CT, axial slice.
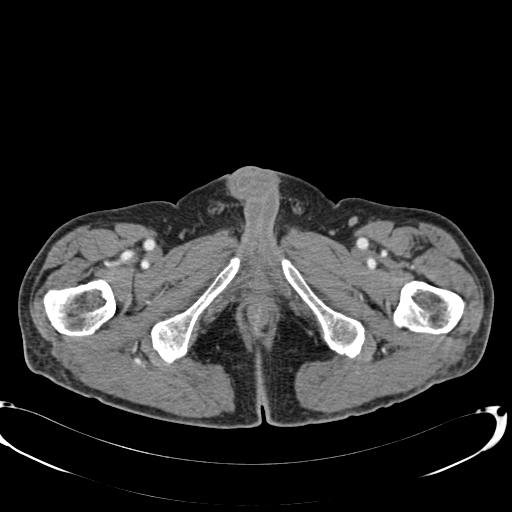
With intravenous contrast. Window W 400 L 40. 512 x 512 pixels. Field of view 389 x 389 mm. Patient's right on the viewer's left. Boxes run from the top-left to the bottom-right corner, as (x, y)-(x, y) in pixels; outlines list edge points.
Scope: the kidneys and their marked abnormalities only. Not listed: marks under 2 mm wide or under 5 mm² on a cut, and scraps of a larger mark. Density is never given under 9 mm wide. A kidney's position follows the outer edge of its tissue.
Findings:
No kidney is on this slice, which lies roughly 22 cm below the level of the kidney.